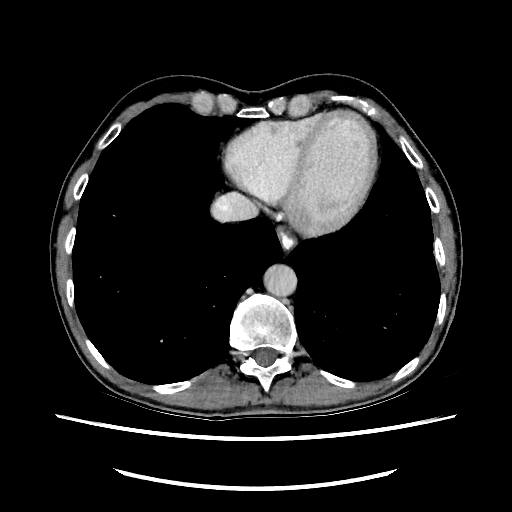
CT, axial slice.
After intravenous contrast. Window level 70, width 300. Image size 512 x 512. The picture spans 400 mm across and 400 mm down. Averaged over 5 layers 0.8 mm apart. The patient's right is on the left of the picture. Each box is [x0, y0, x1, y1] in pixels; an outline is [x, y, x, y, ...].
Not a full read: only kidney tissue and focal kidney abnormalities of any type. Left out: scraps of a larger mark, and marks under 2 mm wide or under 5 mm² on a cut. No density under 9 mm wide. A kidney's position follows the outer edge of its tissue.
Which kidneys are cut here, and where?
This slice is roughly 3 cm above the level of the kidneys and shows no kidney.
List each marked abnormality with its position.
None.